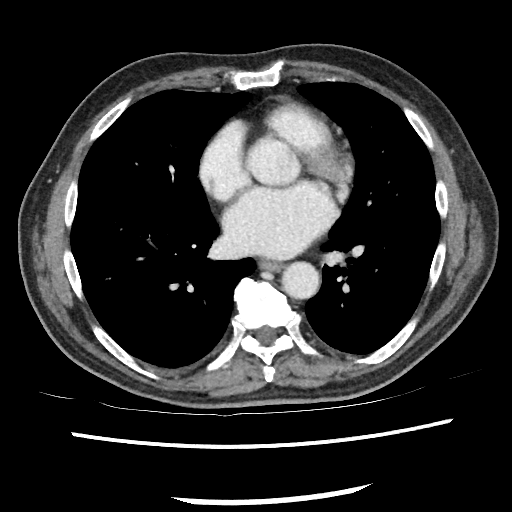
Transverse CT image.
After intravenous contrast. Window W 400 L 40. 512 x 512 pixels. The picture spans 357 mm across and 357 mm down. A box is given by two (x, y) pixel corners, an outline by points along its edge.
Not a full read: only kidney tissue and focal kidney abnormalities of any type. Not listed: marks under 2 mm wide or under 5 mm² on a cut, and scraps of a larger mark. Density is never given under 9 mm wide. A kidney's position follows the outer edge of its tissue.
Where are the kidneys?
No kidney is on this slice, which lies about 10 cm above the level of the kidneys.
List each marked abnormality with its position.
None.